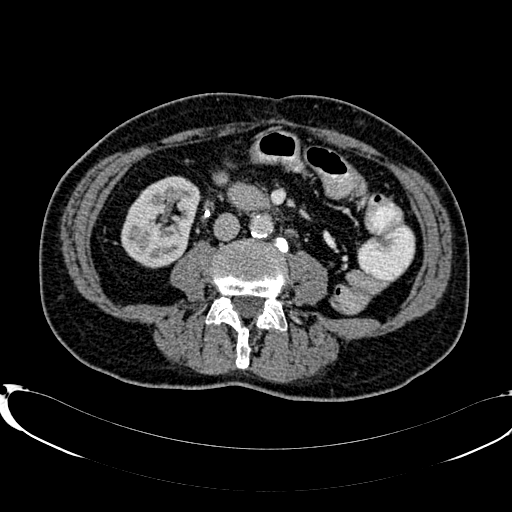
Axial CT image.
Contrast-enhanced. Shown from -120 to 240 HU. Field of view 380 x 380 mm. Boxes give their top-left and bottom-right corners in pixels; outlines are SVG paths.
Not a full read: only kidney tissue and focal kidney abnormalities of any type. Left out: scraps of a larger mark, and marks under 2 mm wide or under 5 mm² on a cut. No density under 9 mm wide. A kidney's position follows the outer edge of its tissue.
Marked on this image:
Right kidney tissue: x1=119 y1=174 x2=202 y2=270. There is no left kidney.
The right kidney shows no marked abnormality here.